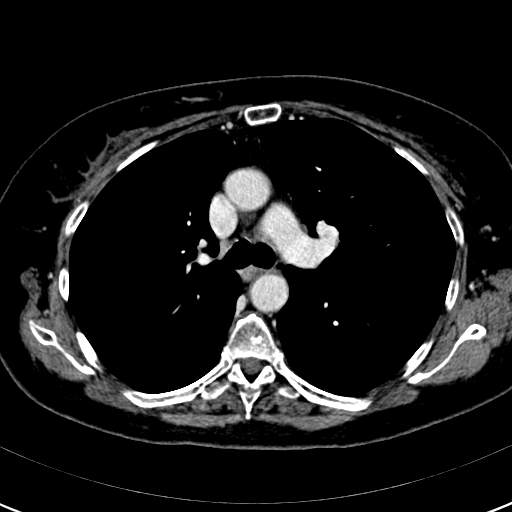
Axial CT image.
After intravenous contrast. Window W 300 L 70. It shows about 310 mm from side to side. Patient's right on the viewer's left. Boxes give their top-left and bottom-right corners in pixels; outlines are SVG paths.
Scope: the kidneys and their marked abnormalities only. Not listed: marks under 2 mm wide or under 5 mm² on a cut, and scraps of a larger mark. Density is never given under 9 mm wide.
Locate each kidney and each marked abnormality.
This slice is about 15 cm above the level of the kidneys and shows no kidney.